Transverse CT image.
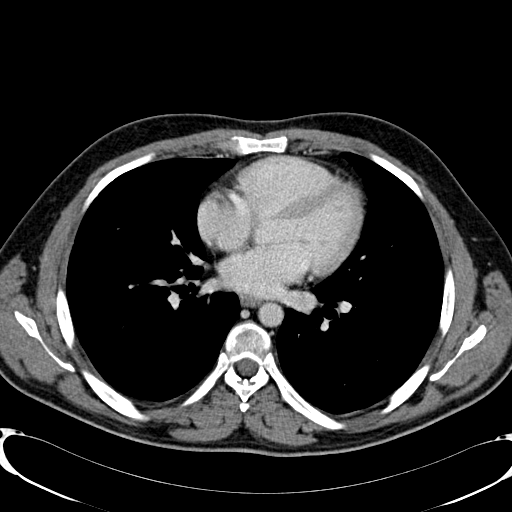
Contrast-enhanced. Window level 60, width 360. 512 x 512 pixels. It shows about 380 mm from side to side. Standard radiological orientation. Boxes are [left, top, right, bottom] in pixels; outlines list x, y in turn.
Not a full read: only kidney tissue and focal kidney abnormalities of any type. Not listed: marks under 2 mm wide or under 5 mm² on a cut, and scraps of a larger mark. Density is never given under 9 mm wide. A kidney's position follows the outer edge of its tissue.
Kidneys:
This slice is roughly 11 cm above the level of the kidneys and shows no kidney.